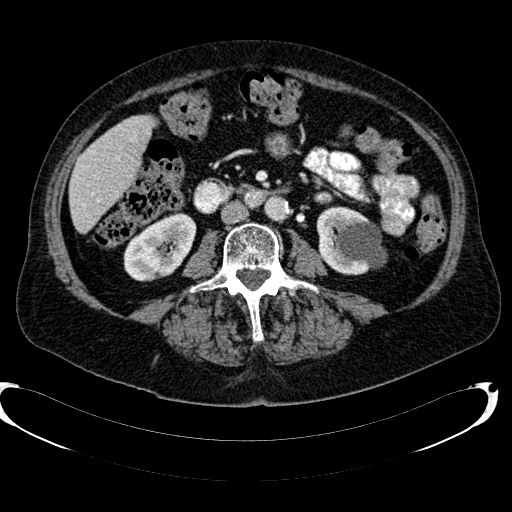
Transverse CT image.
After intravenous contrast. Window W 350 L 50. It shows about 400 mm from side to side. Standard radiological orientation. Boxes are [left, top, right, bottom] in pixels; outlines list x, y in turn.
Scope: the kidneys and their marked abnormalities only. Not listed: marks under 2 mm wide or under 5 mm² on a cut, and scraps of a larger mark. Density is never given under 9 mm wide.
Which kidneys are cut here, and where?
Right kidney tissue: outline [173, 214, 184, 214, 195, 221, 196, 236, 193, 239, 191, 250, 172, 274, 162, 277, 159, 272, 156, 272, 154, 274, 155, 279, 152, 280, 137, 280, 132, 278, 132, 276, 125, 269, 124, 257, 125, 250, 127, 249, 128, 244, 134, 237, 139, 236, 143, 230, 155, 224, 157, 221, 168, 218, 169, 216, 173, 216]. Left kidney tissue: outline [333, 207, 346, 207, 347, 209, 358, 212, 367, 220, 363, 222, 358, 221, 349, 229, 341, 233, 338, 239, 338, 249, 346, 259, 352, 262, 366, 262, 369, 266, 372, 266, 370, 271, 363, 274, 344, 274, 330, 267, 322, 258, 319, 249, 320, 238, 317, 231, 317, 220, 325, 210, 331, 209], at the level of its lower pole.
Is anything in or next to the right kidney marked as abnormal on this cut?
Yes. Focal abnormality of the right kidney, posterior part, 7 by 6 mm, at [153, 271, 163, 280].
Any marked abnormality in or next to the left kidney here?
Yes. Focal abnormality of the left kidney, lateral part, 43 by 36 mm, outline [357, 221, 371, 221, 378, 225, 381, 235, 380, 245, 387, 252, 387, 263, 385, 265, 373, 269, 371, 266, 368, 266, 365, 262, 351, 262, 345, 259, 344, 256, 339, 252, 338, 238, 341, 232, 348, 229]; attenuation near 10 HU, close to water in density.